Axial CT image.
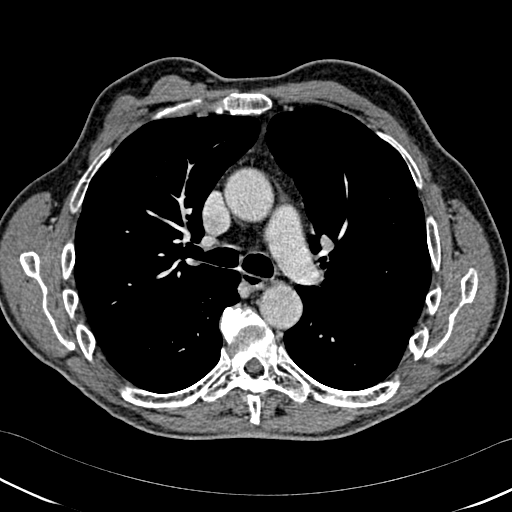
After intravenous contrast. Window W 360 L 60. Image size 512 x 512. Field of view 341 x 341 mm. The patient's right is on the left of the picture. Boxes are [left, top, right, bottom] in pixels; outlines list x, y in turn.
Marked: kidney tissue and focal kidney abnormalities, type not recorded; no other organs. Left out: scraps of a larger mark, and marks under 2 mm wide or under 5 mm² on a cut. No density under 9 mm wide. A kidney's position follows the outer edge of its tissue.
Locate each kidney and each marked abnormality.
No kidney is on this slice, which lies roughly 15 cm above the level of the kidneys.